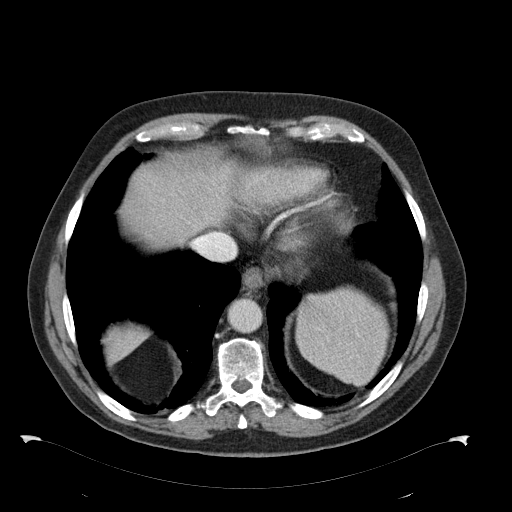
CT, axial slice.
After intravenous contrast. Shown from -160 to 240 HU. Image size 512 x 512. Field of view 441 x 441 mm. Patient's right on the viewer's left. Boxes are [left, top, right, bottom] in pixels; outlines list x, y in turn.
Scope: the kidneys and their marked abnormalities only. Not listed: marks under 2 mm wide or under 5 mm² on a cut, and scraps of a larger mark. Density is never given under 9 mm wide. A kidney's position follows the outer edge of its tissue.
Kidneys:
No kidney is on this slice, which lies roughly 3 cm above the level of the kidneys.